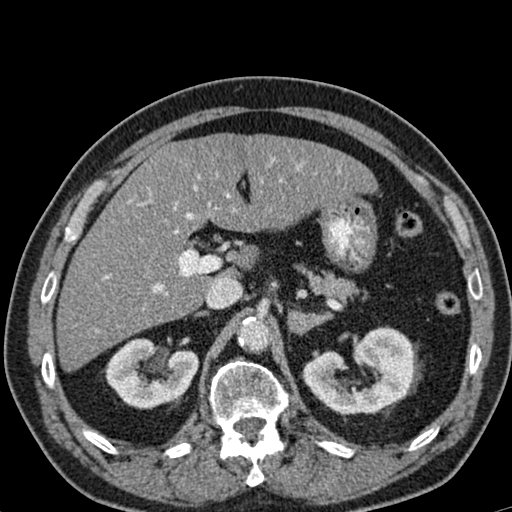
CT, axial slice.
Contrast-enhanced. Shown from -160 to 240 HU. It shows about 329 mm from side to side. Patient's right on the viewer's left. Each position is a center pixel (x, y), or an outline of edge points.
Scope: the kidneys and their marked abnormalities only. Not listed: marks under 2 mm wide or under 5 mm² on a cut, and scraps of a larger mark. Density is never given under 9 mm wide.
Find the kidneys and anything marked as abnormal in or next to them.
Right kidney tissue: outline (137, 339) (149, 340) (153, 346) (152, 354) (134, 366) (136, 373) (142, 382) (152, 382) (163, 377) (168, 371) (169, 359) (177, 352) (189, 351) (193, 352) (197, 356) (199, 366) (197, 366) (197, 373) (195, 375) (195, 379) (194, 376) (193, 380) (190, 381) (190, 386) (187, 392) (185, 392) (173, 401) (170, 401) (165, 404) (159, 404) (153, 407) (152, 409) (140, 409) (137, 407) (133, 407) (119, 397) (109, 381) (109, 366) (115, 355) (126, 344) (132, 340). Left kidney tissue: outline (377, 329) (392, 329) (390, 330) (400, 334) (411, 347) (413, 373) (411, 381) (409, 382) (410, 384) (407, 385) (409, 385) (408, 390) (406, 391) (407, 393) (405, 393) (404, 396) (396, 402) (396, 404) (387, 407) (381, 407) (379, 410) (371, 412) (375, 413) (342, 413) (322, 401) (305, 383) (305, 368) (312, 361) (321, 358) (328, 352) (334, 352) (340, 356) (345, 362) (345, 370) (339, 370) (335, 374) (336, 378) (343, 388) (339, 388) (336, 390) (339, 392) (367, 392) (368, 392) (366, 391) (370, 388) (368, 387) (375, 382) (376, 374) (372, 368) (364, 365) (359, 360) (356, 354) (356, 348) (362, 340) (372, 332) (376, 331).
No focal abnormality is marked in either kidney on this image.